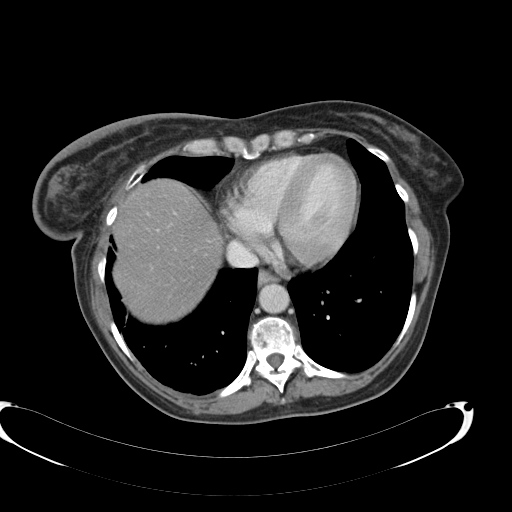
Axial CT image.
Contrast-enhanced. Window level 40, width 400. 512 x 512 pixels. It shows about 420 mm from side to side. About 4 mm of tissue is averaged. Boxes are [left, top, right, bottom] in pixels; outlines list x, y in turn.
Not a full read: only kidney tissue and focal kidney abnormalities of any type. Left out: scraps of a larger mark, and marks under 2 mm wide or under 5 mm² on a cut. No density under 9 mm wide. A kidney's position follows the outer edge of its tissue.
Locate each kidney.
This slice is roughly 6 cm above the level of the kidneys and shows no kidney.
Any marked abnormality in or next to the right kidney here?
No.
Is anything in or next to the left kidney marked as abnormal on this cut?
No.